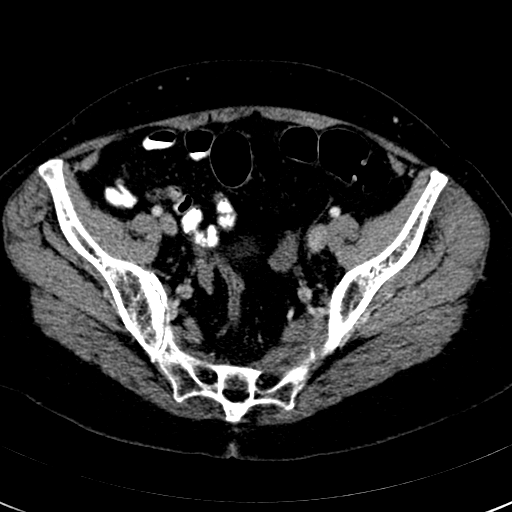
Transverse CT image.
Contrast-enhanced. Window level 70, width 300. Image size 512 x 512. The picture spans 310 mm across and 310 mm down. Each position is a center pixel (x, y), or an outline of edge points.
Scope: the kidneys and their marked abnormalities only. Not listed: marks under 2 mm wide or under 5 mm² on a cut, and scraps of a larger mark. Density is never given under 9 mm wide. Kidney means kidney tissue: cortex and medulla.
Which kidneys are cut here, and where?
The slice lies below the level of the kidneys, by about 14 cm; no kidney tissue is cut.
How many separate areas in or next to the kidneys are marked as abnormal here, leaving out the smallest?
None.